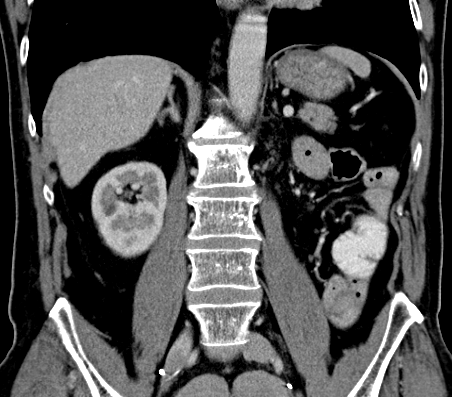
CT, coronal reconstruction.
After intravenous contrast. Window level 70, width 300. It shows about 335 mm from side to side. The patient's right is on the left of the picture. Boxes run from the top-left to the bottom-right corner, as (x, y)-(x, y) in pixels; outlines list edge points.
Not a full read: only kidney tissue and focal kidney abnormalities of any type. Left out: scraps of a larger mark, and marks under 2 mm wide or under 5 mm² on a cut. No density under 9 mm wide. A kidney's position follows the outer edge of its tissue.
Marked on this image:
The right renal parenchyma is at (89, 159)-(169, 258). No left kidney on this image.
Focal lesion of the right kidney, lateral part, 9 x 5 mm, at (105, 205)-(117, 217).